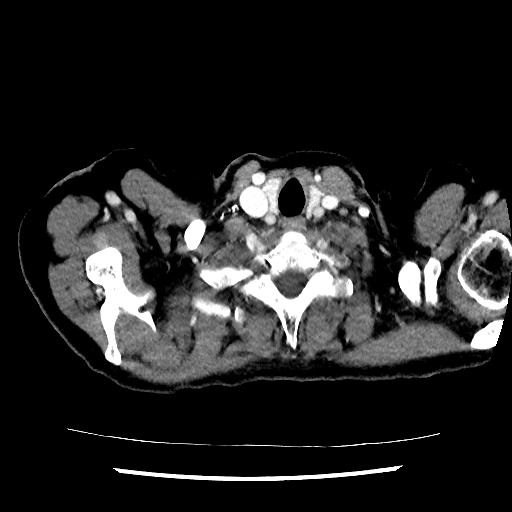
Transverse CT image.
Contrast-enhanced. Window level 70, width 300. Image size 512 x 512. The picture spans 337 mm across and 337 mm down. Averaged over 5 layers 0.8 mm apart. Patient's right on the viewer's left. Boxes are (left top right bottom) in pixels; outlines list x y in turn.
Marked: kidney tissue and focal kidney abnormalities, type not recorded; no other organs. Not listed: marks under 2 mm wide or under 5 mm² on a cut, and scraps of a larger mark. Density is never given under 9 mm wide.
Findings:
The slice lies above the level of the kidneys, by about 27 cm; no kidney tissue is cut.